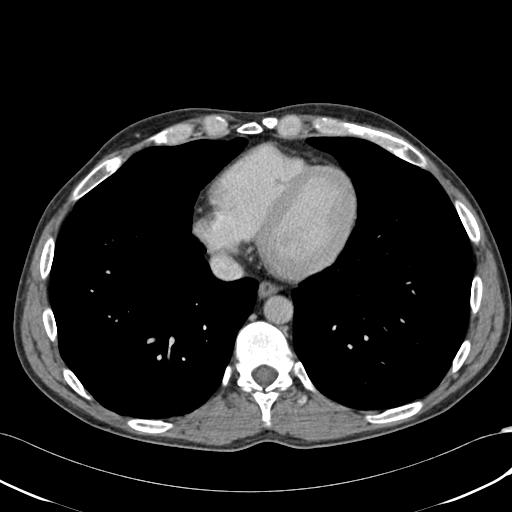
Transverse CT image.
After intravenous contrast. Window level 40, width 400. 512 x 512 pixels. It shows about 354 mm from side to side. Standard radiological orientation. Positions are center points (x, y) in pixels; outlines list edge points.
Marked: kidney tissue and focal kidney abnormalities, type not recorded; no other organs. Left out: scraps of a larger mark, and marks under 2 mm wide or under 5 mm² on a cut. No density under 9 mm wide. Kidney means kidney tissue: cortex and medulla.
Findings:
No kidney is on this slice, which lies about 8 cm above the level of the kidneys.